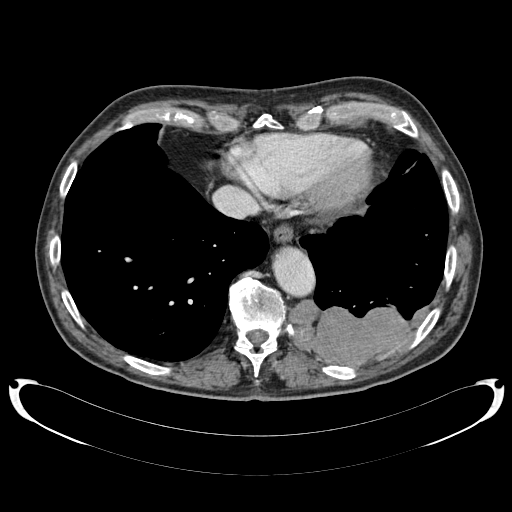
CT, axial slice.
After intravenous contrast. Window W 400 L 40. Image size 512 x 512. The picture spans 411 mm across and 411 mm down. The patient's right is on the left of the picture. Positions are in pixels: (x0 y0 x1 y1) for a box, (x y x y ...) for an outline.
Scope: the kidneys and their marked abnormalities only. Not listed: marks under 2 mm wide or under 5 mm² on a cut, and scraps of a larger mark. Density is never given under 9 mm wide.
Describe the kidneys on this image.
No kidney is on this slice, which lies about 6 cm above the level of the kidneys.